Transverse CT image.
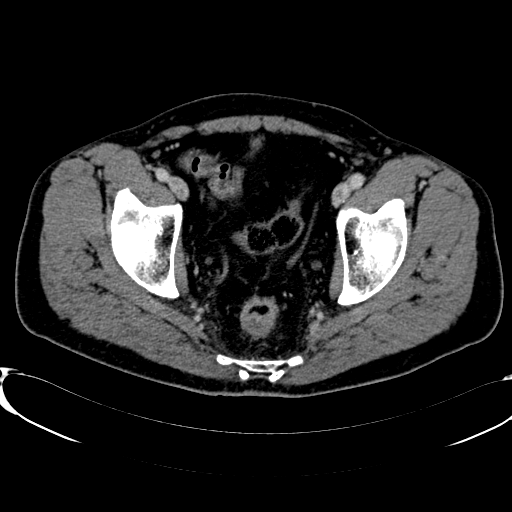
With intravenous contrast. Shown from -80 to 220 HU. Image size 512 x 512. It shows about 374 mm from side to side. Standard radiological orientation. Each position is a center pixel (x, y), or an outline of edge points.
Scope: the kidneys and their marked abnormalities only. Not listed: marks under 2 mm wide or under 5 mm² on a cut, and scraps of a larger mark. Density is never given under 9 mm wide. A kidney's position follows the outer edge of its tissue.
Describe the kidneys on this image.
This slice is about 16 cm below the level of the kidneys and shows no kidney.